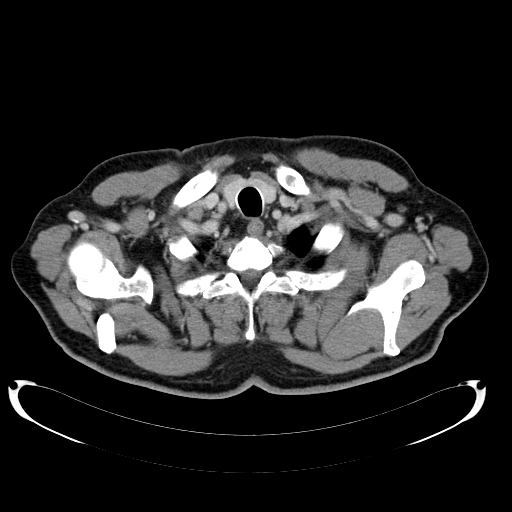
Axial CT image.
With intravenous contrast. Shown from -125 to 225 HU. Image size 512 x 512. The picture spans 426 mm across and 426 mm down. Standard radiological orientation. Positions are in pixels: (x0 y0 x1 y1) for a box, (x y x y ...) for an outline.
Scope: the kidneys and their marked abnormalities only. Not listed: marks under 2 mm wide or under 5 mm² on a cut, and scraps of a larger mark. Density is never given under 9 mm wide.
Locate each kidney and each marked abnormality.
No kidney is on this slice, which lies roughly 26 cm above the level of the kidneys.